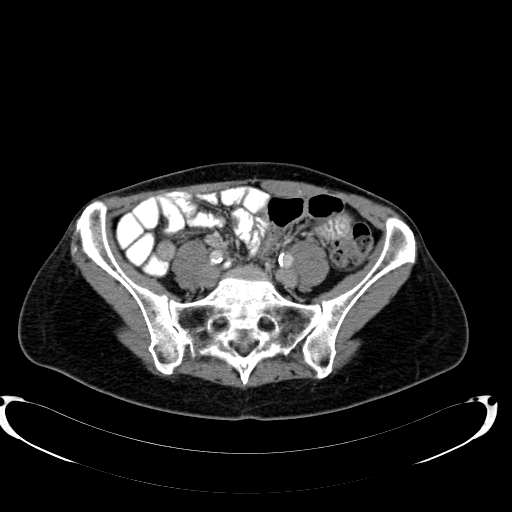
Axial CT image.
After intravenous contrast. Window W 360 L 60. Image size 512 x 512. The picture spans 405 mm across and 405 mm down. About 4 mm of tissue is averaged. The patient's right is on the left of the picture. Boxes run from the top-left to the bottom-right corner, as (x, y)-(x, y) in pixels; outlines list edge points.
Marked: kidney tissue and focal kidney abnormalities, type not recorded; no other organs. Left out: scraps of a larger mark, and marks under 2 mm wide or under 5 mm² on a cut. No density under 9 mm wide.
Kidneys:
The slice lies below the level of the kidney, by roughly 7 cm; no kidney tissue is cut.